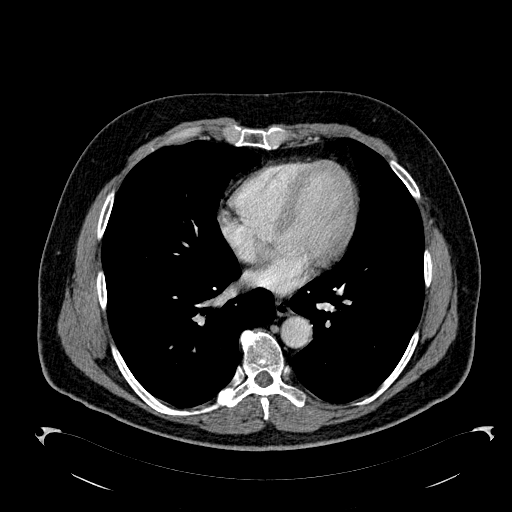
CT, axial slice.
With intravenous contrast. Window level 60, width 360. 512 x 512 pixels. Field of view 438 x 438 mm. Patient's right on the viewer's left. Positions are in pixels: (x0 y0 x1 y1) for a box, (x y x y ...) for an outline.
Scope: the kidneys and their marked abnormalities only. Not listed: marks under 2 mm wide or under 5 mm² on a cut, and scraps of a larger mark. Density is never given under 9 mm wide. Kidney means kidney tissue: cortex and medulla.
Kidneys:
The slice lies above the level of the kidneys, by about 12 cm; no kidney tissue is cut.